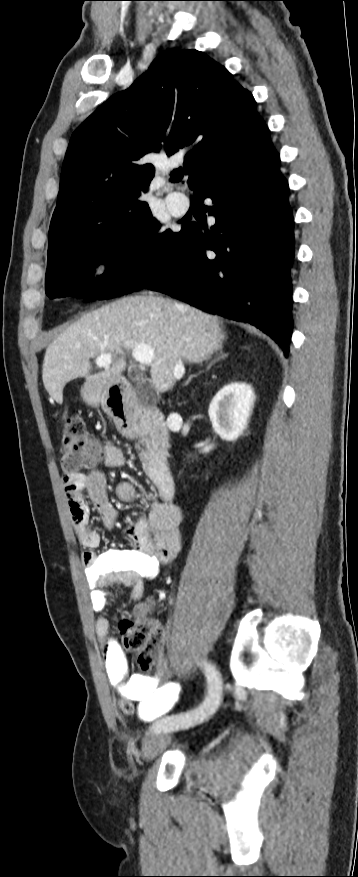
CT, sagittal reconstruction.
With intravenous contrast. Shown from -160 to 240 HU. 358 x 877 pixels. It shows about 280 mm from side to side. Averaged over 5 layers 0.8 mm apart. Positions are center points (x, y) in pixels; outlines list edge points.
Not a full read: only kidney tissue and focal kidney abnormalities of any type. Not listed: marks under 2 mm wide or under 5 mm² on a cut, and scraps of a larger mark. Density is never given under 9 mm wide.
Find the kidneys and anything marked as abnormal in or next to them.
Right kidney tissue: outline (233, 381) (240, 381) (249, 384) (254, 391) (255, 399) (246, 429) (235, 441) (228, 442) (222, 440) (214, 432) (212, 423) (209, 419) (209, 405) (218, 391) (225, 385).
The right kidney shows no marked abnormality here.